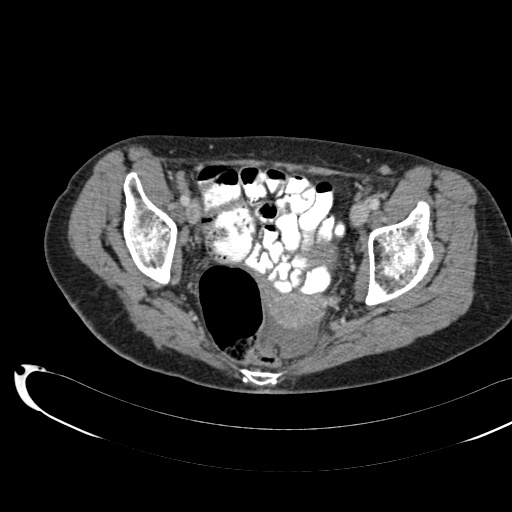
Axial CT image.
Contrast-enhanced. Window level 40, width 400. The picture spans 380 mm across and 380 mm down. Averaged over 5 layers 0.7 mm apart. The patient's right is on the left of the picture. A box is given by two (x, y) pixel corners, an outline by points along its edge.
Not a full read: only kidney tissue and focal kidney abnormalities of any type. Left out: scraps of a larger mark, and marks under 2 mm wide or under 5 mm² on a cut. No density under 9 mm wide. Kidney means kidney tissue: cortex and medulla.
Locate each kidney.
The slice lies below the level of the kidneys, by roughly 17 cm; no kidney tissue is cut.
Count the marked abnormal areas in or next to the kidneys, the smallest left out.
None.